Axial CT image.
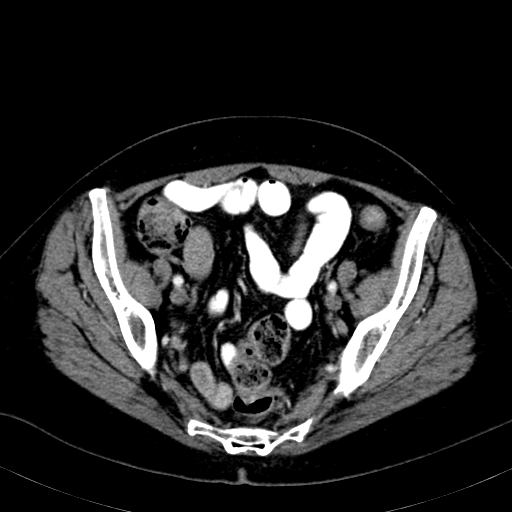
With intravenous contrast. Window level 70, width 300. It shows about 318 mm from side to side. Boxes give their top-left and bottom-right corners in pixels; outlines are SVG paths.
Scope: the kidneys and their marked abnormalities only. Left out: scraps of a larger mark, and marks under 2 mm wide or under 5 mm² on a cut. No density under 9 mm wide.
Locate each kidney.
The slice lies below the level of the kidneys, by roughly 12 cm; no kidney tissue is cut.
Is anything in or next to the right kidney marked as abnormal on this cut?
No.
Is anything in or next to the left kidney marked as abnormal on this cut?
No.